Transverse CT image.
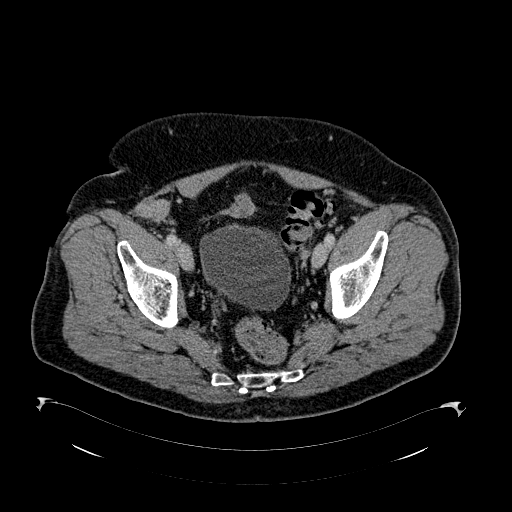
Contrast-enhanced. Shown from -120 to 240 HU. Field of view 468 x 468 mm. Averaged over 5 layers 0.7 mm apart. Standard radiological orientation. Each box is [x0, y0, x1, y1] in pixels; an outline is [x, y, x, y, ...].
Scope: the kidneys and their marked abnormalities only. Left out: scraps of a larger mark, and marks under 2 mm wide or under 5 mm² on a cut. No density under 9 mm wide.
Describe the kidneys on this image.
The slice lies below the level of the kidneys, by about 17 cm; no kidney tissue is cut.